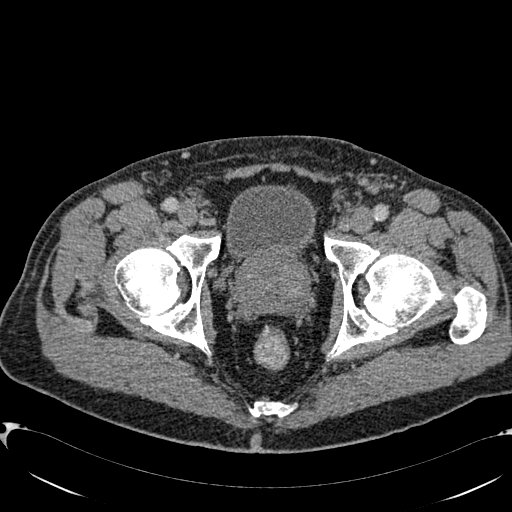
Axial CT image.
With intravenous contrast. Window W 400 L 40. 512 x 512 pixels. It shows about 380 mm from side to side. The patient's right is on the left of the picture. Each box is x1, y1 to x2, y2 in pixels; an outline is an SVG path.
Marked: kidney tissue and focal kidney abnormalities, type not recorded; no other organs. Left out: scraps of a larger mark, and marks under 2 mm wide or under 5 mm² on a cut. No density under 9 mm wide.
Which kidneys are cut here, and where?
The slice lies below the level of the kidney, by about 18 cm; no kidney tissue is cut.
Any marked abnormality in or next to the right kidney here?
No.
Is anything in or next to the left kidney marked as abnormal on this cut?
No.